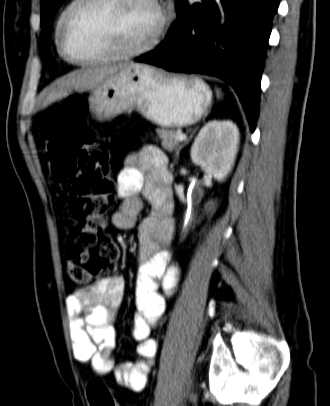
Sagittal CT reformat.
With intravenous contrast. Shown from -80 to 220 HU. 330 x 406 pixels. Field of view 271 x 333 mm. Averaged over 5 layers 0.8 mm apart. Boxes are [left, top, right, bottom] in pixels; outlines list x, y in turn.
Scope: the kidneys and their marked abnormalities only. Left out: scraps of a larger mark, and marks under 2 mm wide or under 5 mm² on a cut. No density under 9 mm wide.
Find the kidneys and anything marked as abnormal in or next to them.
The left renal parenchyma is at [189, 118, 241, 183].
No focal abnormality is marked in the left kidney on this image.